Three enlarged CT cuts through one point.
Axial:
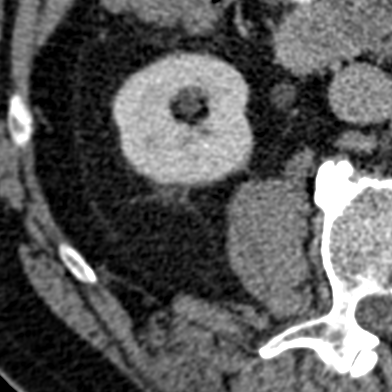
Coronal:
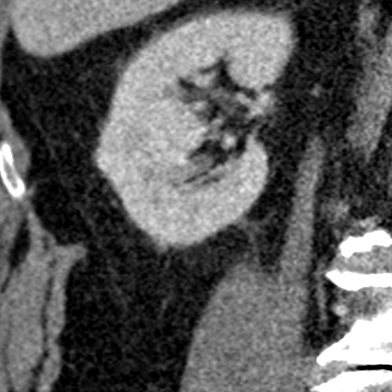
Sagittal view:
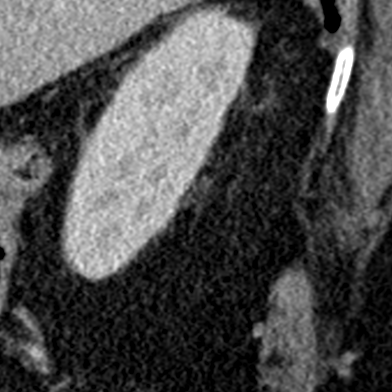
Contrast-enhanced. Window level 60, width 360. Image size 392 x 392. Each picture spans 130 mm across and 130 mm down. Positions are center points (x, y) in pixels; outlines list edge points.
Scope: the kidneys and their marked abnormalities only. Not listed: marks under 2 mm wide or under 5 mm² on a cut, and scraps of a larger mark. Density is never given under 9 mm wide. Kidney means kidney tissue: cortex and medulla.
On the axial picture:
Right kidney tissue: outline (185, 52) (199, 52) (215, 59) (224, 59) (223, 62) (231, 66) (232, 69) (241, 76) (241, 80) (247, 84) (248, 102) (245, 108) (245, 119) (248, 131) (252, 135) (252, 145) (245, 164) (242, 165) (238, 171) (228, 174) (226, 178) (193, 183) (189, 187) (175, 187) (173, 184) (166, 184) (153, 180) (150, 175) (136, 169) (130, 161) (130, 158) (125, 155) (121, 142) (120, 127) (114, 121) (114, 101) (118, 99) (123, 85) (128, 82) (133, 75) (146, 70) (149, 66) (158, 63) (164, 57), cut through its lower pole.
No lesion is recorded in the right kidney on this cut.
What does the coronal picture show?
Right kidney tissue: outline (223, 10) (258, 10) (268, 14) (284, 16) (289, 27) (289, 51) (286, 62) (276, 80) (272, 84) (260, 89) (253, 89) (241, 84) (232, 75) (231, 69) (233, 63) (226, 55) (223, 55) (217, 59) (197, 77) (184, 80) (181, 83) (184, 101) (199, 128) (199, 142) (196, 149) (191, 154) (191, 158) (196, 165) (196, 175) (200, 178) (204, 178) (229, 157) (239, 154) (252, 140) (257, 140) (266, 158) (264, 182) (261, 191) (252, 201) (247, 211) (236, 222) (222, 228) (207, 239) (201, 241) (191, 244) (164, 244) (153, 238) (133, 220) (129, 211) (123, 204) (118, 190) (104, 174) (99, 165) (97, 153) (102, 140) (102, 131) (111, 113) (114, 94) (119, 87) (123, 72) (135, 54) (162, 31) (175, 27) (192, 17) (212, 14).
No lesion is recorded in the right kidney on this cut.
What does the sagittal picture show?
Right kidney tissue: outline (210, 8) (220, 9) (225, 14) (250, 26) (252, 29) (253, 42) (248, 64) (244, 71) (241, 89) (232, 99) (228, 111) (223, 116) (218, 135) (213, 140) (209, 152) (203, 159) (197, 174) (191, 181) (179, 204) (175, 207) (171, 217) (132, 258) (125, 262) (119, 269) (103, 277) (87, 277) (75, 269) (65, 249) (66, 214) (70, 205) (77, 166) (81, 160) (86, 139) (94, 131) (104, 112) (111, 105) (113, 97) (120, 87) (126, 73) (142, 59) (146, 52) (168, 36) (186, 18).
No focal abnormality is marked in the right kidney on this image.